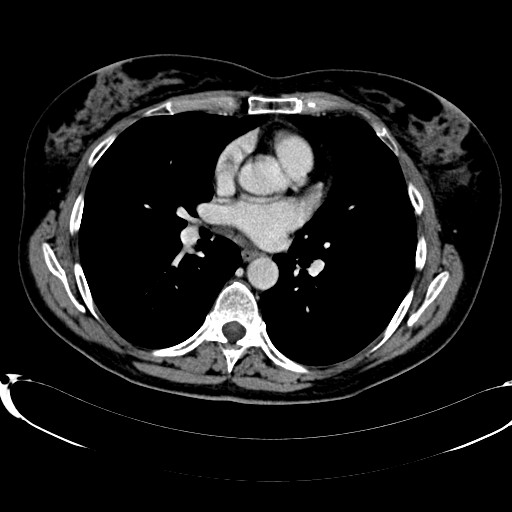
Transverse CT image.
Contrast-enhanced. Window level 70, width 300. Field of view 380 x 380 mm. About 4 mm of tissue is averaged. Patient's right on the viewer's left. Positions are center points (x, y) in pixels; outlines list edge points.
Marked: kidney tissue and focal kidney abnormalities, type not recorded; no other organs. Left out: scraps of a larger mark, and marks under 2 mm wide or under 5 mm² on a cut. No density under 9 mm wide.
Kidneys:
The slice lies above the level of the kidneys, by roughly 15 cm; no kidney tissue is cut.